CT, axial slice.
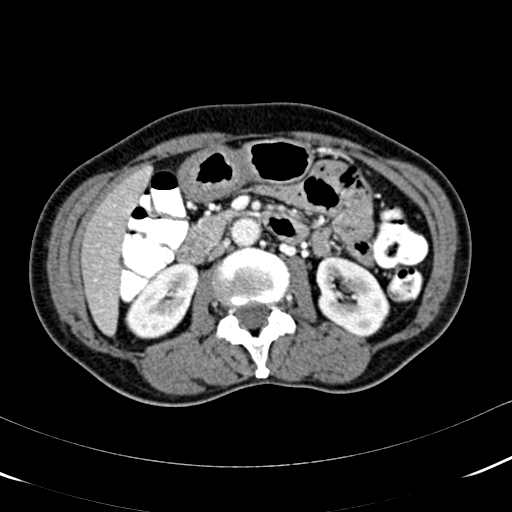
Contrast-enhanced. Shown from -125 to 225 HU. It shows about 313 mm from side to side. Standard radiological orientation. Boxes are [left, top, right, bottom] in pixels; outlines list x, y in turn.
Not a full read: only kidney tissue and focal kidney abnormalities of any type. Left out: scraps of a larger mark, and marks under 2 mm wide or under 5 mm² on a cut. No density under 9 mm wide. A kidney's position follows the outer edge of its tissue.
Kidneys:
Right kidney tissue: [126, 261, 201, 340], at the level of its lower third. Left kidney tissue: [315, 255, 390, 339], cut through its lower third.
No focal abnormality is marked in either kidney on this image.